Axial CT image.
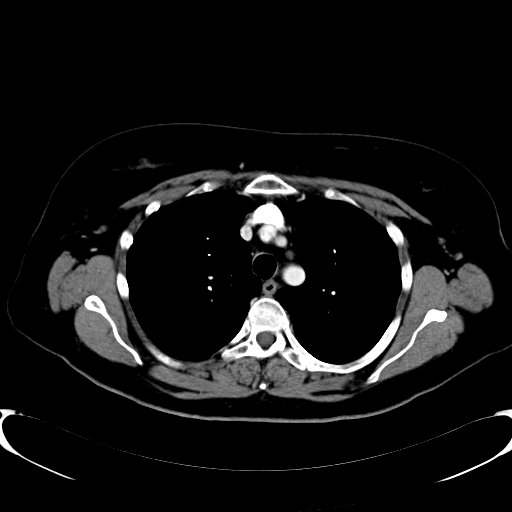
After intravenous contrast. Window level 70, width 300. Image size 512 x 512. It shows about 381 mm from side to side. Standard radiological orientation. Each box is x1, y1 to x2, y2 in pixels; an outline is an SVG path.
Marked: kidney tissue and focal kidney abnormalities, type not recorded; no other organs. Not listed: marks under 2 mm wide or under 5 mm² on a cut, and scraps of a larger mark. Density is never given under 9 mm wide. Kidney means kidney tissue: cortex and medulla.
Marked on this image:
The slice lies above the level of the kidneys, by roughly 22 cm; no kidney tissue is cut.